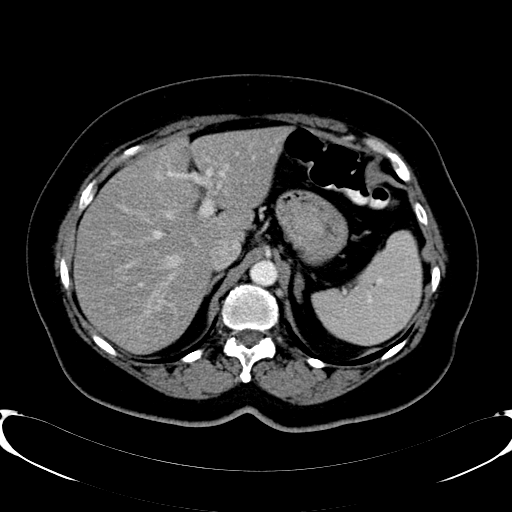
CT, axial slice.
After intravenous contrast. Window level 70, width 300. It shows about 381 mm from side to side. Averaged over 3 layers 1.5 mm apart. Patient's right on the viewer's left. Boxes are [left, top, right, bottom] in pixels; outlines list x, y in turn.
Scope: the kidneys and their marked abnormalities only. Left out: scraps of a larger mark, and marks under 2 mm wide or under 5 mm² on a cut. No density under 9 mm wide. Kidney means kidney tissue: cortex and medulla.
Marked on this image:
No kidney is on this slice, which lies less than 3 cm above the level of the kidneys.